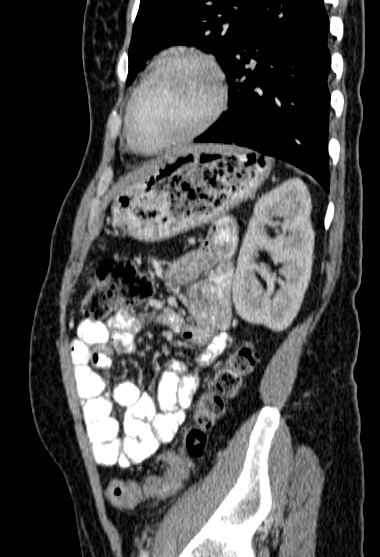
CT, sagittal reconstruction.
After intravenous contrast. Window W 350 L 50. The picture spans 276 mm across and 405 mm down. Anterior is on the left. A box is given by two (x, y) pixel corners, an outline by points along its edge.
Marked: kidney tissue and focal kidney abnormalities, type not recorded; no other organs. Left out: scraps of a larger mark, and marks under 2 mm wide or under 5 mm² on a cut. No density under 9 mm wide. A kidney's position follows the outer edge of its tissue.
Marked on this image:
Left kidney tissue: (231, 176)-(317, 334).
No lesion is recorded in the left kidney on this cut.